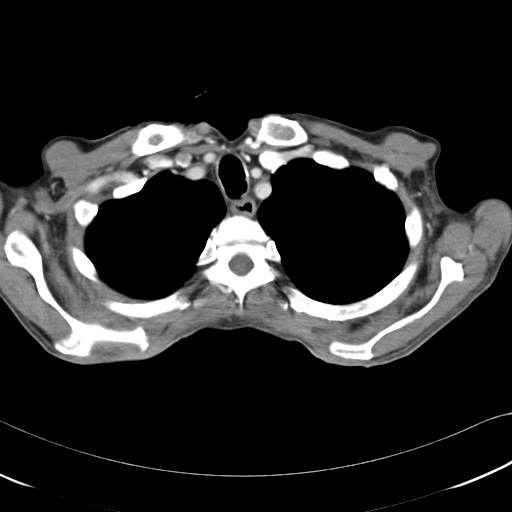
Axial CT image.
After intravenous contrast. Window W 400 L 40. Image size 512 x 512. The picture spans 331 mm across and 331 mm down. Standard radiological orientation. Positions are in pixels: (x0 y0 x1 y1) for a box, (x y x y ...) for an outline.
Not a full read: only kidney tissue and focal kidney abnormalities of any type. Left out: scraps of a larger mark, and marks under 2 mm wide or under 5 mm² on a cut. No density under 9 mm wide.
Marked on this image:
This slice is roughly 21 cm above the level of the kidneys and shows no kidney.